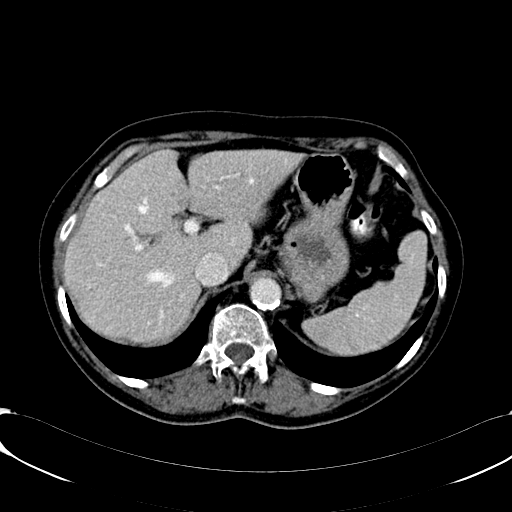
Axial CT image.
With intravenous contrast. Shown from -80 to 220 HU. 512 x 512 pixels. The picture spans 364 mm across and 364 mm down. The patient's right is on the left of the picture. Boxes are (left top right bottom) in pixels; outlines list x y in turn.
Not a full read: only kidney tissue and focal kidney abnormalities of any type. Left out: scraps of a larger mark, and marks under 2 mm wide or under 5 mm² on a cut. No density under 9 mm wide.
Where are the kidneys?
The slice lies above the level of the kidneys, by about 3 cm; no kidney tissue is cut.
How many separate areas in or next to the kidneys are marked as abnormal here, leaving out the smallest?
None.